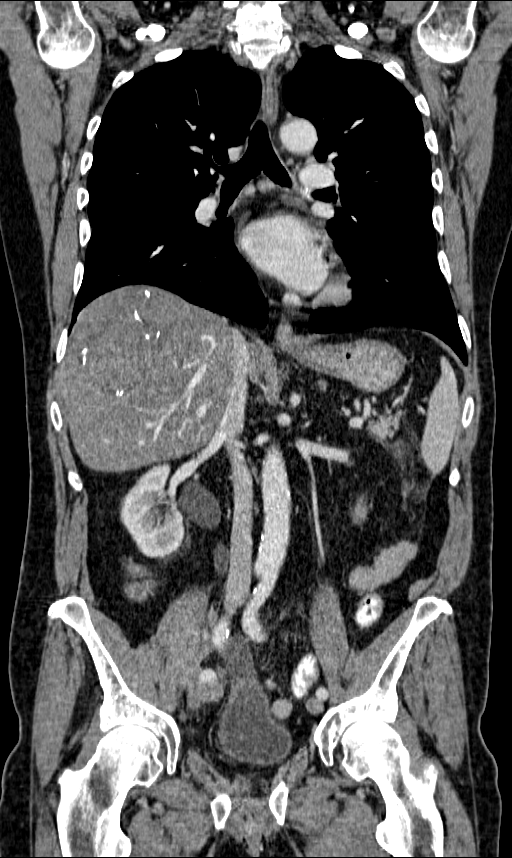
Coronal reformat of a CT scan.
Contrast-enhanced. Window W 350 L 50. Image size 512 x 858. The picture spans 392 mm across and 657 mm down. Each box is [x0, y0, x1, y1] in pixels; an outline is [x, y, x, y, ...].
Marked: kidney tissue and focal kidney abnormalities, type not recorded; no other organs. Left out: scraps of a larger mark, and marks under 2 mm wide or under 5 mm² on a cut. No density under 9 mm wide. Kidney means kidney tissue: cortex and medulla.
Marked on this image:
The right renal parenchyma is at [119, 462, 186, 560]. The left renal parenchyma is at [352, 502, 366, 524].
No focal lesion is recorded in either kidney on this cut.